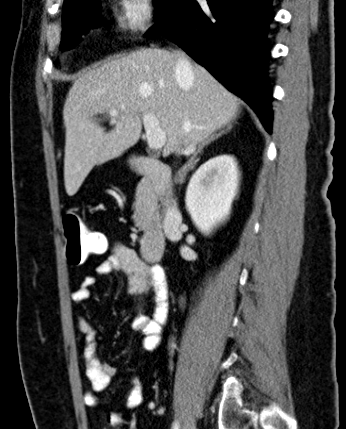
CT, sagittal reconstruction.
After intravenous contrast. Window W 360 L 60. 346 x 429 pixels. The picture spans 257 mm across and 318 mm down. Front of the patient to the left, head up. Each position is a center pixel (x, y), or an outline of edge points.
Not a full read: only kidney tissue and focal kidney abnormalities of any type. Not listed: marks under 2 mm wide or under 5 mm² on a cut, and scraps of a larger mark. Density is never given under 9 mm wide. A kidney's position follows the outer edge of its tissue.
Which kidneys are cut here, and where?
Right kidney tissue: outline (223, 155) (230, 155) (237, 160) (240, 166) (239, 173) (242, 177) (242, 185) (232, 205) (232, 214) (219, 229) (210, 235) (204, 235) (196, 227) (185, 207) (186, 188) (190, 178) (199, 166) (213, 157).
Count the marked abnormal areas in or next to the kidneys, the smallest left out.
None.
The right kidney shows no marked focal lesion here.